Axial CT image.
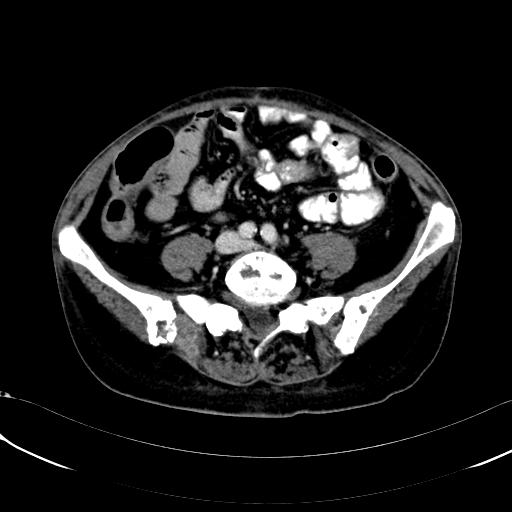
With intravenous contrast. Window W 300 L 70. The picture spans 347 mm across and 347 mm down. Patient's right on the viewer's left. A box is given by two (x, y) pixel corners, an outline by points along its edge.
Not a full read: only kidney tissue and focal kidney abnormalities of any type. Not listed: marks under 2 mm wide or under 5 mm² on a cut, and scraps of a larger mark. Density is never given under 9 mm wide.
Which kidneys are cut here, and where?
This slice is about 3 cm below the level of the kidneys and shows no kidney.
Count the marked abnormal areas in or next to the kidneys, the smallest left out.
None.